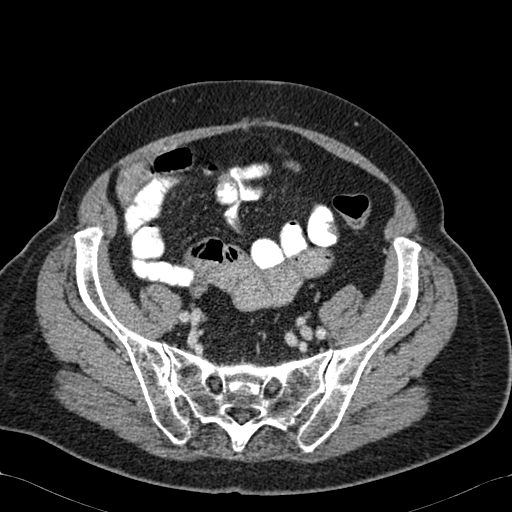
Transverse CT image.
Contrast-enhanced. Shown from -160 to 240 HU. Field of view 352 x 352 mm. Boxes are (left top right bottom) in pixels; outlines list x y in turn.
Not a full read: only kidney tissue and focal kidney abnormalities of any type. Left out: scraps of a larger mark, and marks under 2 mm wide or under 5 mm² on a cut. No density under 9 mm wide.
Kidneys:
The slice lies below the level of the kidney, by roughly 8 cm; no kidney tissue is cut.